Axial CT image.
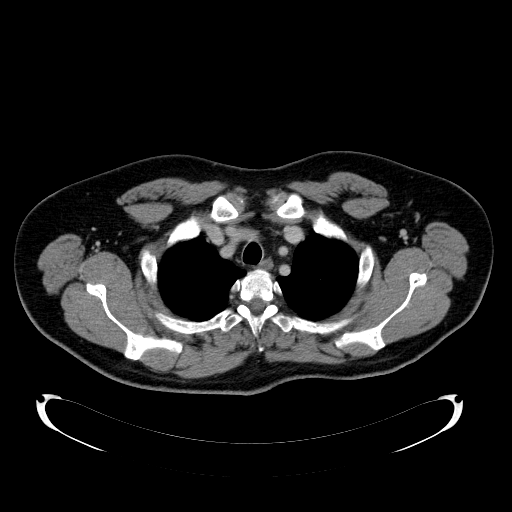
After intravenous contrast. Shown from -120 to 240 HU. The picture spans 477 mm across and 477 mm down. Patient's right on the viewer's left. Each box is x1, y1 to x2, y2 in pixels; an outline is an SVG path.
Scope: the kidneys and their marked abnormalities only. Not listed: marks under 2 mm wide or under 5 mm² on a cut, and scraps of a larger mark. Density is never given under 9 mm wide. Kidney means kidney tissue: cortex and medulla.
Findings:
This slice is roughly 23 cm above the level of the kidneys and shows no kidney.